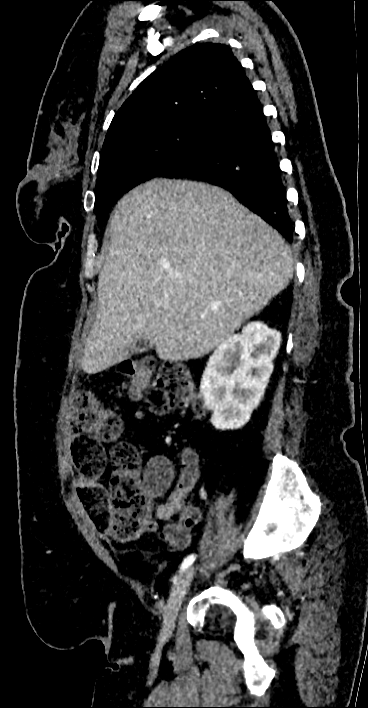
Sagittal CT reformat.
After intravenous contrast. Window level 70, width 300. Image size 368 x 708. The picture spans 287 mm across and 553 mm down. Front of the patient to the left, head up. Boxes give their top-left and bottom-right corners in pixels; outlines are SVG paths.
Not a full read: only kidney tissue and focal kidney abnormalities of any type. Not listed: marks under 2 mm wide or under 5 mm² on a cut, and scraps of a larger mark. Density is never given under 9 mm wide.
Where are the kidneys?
The right renal parenchyma is at x1=199 y1=320 x2=284 y2=432.
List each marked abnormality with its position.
The right kidney shows no marked focal abnormality here.